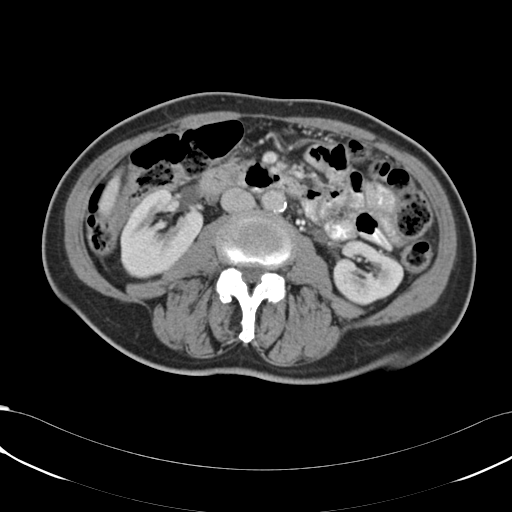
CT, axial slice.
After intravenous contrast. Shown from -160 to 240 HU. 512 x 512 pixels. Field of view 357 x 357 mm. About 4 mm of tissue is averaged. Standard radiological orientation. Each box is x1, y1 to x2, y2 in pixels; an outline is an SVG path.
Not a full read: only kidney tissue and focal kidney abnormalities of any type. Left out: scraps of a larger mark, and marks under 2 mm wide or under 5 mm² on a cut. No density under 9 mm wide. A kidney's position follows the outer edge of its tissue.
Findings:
The right renal parenchyma is at x1=119 y1=187 x2=204 y2=279, at the level of its interpolar region. Left kidney tissue: x1=332 y1=239 x2=405 y2=306.
No abnormality is recorded in either kidney on this cut.